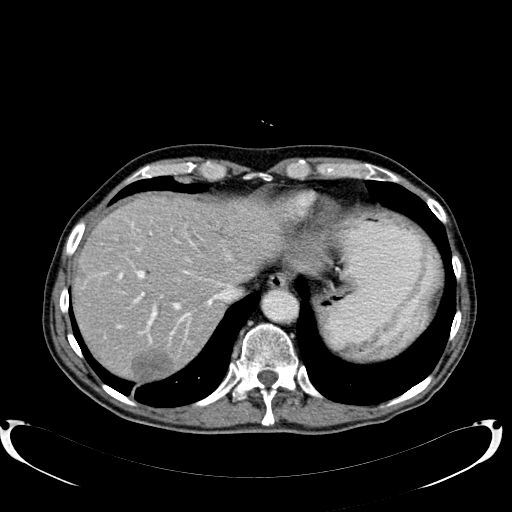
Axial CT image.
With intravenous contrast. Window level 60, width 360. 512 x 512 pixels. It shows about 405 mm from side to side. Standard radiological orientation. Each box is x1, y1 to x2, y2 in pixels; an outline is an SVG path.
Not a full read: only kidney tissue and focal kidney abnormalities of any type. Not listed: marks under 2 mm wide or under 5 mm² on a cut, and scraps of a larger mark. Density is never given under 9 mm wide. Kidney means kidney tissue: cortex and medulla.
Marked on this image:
This slice is roughly 6 cm above the level of the kidney and shows no kidney.